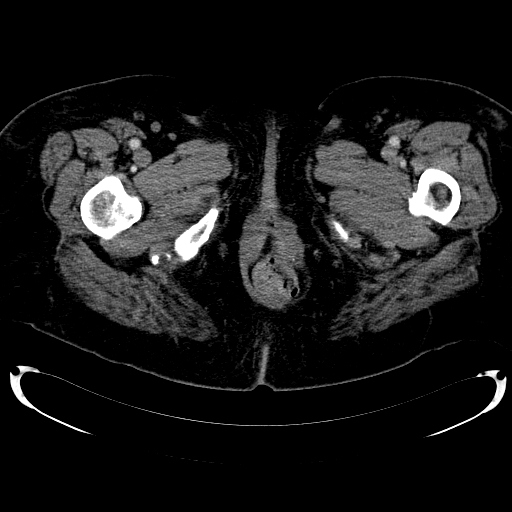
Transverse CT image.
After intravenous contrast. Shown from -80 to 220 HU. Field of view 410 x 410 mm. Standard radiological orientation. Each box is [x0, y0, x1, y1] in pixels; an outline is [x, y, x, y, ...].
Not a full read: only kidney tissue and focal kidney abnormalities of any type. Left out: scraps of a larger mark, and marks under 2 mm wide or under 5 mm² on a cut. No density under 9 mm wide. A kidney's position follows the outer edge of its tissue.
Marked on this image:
The slice lies below the level of the kidney, by roughly 22 cm; no kidney tissue is cut.